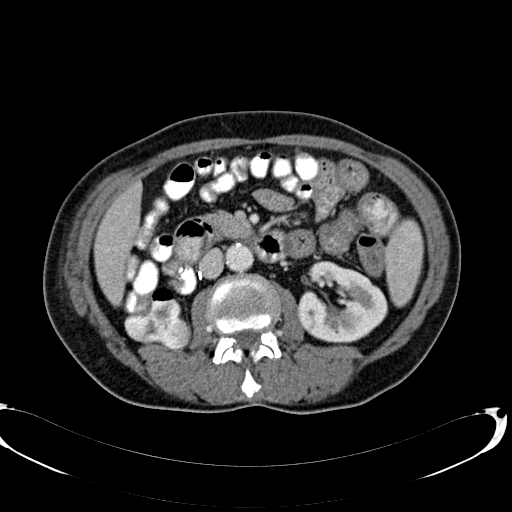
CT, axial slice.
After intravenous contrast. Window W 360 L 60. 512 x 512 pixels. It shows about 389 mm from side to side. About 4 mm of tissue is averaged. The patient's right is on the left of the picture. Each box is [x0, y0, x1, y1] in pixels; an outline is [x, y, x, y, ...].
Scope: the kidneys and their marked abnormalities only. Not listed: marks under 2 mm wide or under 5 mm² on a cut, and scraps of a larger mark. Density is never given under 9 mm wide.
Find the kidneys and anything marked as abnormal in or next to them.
The right kidney is absent. The left renal parenchyma is at [297, 260, 390, 344].